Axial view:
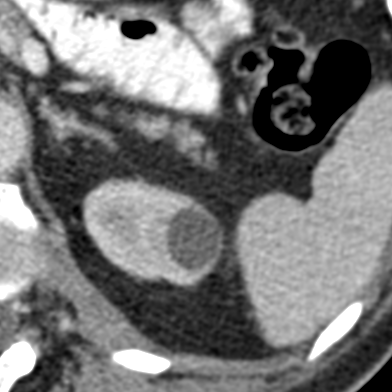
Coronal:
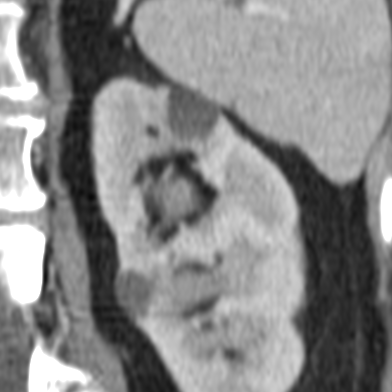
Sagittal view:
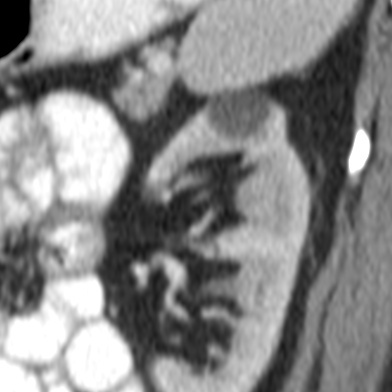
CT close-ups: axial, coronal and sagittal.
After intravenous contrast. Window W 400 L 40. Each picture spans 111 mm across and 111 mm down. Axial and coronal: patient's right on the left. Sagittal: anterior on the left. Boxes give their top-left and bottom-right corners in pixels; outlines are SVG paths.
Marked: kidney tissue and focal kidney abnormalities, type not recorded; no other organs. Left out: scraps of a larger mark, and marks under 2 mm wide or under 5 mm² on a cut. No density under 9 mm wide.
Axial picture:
Left kidney tissue: outline M126 181L135 184H149L151 188H159L163 191H170L172 195L189 198L192 205L181 210L168 223L166 239L171 256L182 267L191 271H199L196 281H192L191 285L183 286L173 281H164L161 276H135L129 274L126 269L115 267L99 251L94 235L90 233L87 225V199L94 194L100 184L124 183Z, cut through its upper pole.
Abnormality of the left kidney, lateral part, 19 x 16 mm, outline M190 205L206 208L218 220L220 234L223 238L215 259L196 271L181 267L171 257L166 240L168 222L180 210Z; average density 5 HU, near water density, hypodense to the adjacent parenchyma (120 HU).
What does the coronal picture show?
Left kidney tissue: outline M122 77L139 79L151 84H173L174 88L170 91L168 98L167 123L171 133L181 141L185 142L192 137H207L217 119L224 117L233 127L237 136L246 138L252 147L257 148L270 160L292 192L299 214L304 268L303 306L298 322L304 358L297 380L289 391H182L164 365L156 346L137 325L136 319L146 312L149 303L154 298L156 287L149 276L133 271H125L119 267L118 250L113 234L98 200L94 157V116L97 98L107 84Z.
14 x 12 mm abnormality of the left kidney, medial part, outline M121 270H133L141 274L149 275L152 277L157 286V295L150 304L144 316L130 318L116 299L113 281L117 273Z.
Abnormality of the left kidney, upper pole, 17 x 16 mm, outline M172 89H185L194 94H200L224 107L210 136L206 138L194 137L187 142H182L170 133L167 125L166 109L169 91Z.
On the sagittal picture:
Left kidney tissue: outline M272 104L278 105L285 116L288 144L302 163L311 191L305 240L275 351L250 391H159L154 382V365L158 358L173 356L195 371L205 370L218 362L231 343L232 329L238 311L234 295V284L238 270L237 267L223 258L218 251L224 234L239 214L237 193L248 176L249 170L239 155L229 158H200L186 167L177 178L160 191L153 190L150 186L151 169L171 145L173 139L193 117L200 113L204 112L209 116L223 136L241 139L258 134L270 113Z (cut off by the picture's edge).
- The left kidney has an abnormality of 19 x 14 mm, upper pole, outline M251 89L264 91L271 101L270 115L263 129L257 136L244 139L222 136L206 114L205 106L208 99L211 96L235 94Z.
The abnormality at x1=164 y1=203 x2=225 y2=273 (axial), x1=164 y1=87 x2=226 y2=144 (coronal) and x1=203 y1=87 x2=273 y2=141 (sagittal) is one and the same: left kidney, lateral upper pole, transverse 16 mm, AP 19 mm, craniocaudal 15 mm.